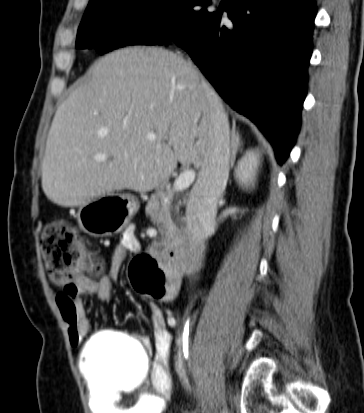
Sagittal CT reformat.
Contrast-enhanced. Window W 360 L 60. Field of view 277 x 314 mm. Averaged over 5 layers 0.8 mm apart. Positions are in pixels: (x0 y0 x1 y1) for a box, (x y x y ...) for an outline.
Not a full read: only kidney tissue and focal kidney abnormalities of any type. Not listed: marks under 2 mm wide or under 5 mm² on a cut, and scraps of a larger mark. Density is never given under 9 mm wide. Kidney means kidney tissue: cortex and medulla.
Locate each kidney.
Right kidney tissue: (234 148 261 191).
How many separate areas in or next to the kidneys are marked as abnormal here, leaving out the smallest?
None.
No focal abnormality is marked in the right kidney on this image.